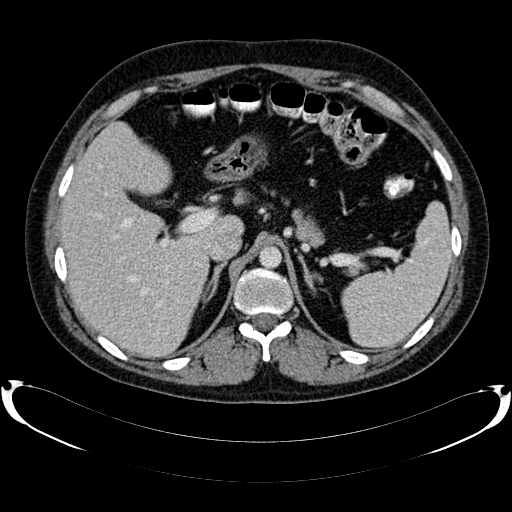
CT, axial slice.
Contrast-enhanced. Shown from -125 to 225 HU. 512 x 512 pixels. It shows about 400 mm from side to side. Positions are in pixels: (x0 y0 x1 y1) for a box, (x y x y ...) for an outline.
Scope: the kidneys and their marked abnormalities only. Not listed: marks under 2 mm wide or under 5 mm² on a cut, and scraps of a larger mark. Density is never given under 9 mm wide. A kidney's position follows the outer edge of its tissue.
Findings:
The slice lies above the level of the kidneys, by less than 3 cm; no kidney tissue is cut.